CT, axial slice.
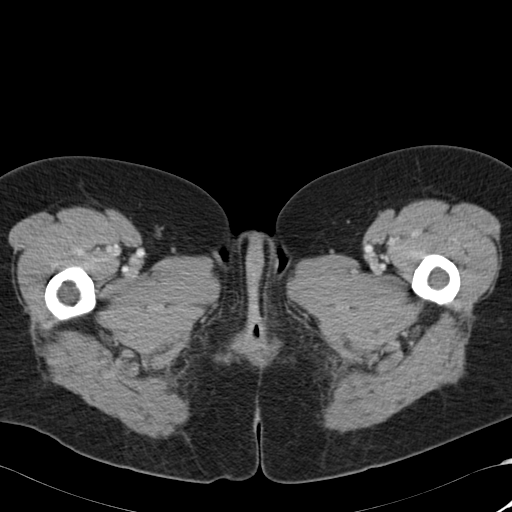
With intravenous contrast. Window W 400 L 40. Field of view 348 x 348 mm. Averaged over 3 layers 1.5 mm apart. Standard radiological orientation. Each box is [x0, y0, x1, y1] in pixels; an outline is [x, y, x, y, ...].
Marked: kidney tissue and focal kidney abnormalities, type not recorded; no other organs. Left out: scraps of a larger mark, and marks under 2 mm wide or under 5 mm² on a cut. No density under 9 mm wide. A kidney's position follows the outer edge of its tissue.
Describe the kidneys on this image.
No kidney is on this slice, which lies about 21 cm below the level of the kidneys.